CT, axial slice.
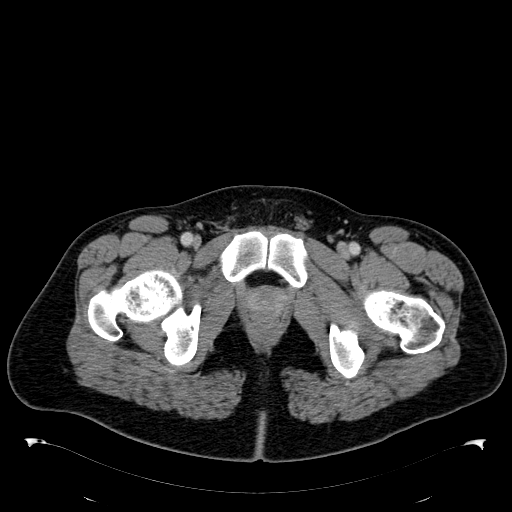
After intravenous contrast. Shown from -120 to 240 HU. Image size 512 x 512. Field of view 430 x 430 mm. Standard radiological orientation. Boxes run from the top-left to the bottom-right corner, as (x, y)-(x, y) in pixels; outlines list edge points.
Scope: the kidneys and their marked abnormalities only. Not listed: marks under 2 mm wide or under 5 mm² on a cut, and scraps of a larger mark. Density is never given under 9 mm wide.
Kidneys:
This slice is about 23 cm below the level of the kidneys and shows no kidney.